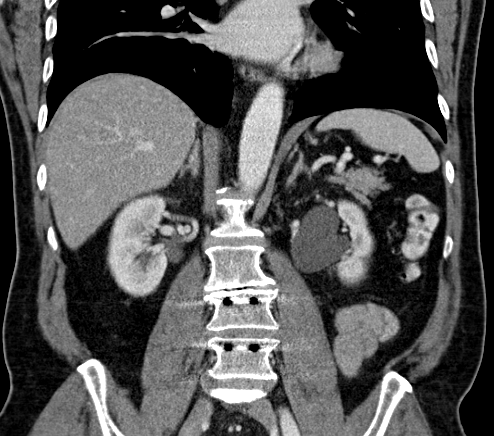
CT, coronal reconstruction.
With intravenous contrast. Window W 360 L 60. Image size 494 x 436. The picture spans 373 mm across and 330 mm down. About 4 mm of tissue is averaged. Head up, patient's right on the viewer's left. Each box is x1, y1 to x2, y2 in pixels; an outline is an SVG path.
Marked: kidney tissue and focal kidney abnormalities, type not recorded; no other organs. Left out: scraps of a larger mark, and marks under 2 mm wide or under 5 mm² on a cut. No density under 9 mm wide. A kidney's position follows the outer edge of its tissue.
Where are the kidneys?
Right kidney x1=106 y1=193 x2=170 y2=298. Left kidney tissue: x1=336 y1=199 x2=374 y2=285.
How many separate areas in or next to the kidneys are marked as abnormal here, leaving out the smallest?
None.
No focal abnormality is recorded in either kidney on this cut.